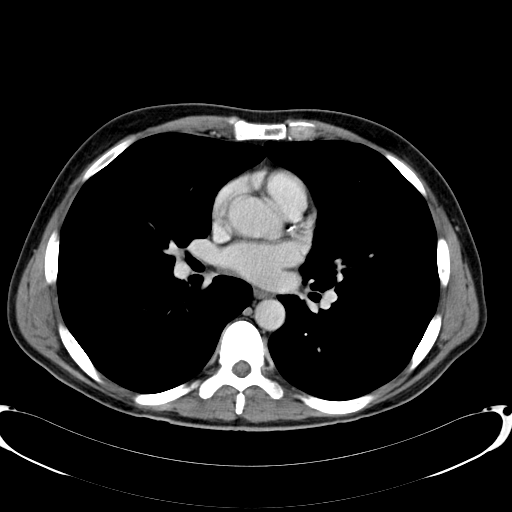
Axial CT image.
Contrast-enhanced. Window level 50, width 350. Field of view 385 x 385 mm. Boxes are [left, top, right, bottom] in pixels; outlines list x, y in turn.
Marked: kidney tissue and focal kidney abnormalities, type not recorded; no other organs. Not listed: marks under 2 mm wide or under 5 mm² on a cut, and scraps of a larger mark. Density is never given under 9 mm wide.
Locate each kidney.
No kidney is on this slice, which lies roughly 15 cm above the level of the kidneys.
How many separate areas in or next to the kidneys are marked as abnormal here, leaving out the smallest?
None.